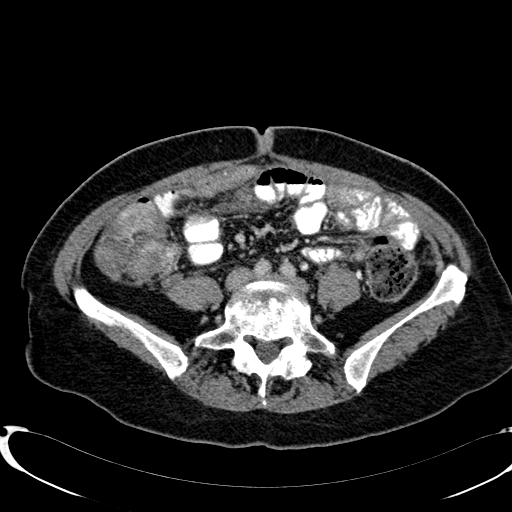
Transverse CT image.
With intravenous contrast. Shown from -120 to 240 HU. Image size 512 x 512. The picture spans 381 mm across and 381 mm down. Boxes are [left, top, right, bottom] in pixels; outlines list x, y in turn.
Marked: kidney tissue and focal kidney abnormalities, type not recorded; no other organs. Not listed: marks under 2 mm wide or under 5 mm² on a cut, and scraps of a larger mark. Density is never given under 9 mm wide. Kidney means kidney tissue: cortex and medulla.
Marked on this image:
This slice is about 3 cm below the level of the kidneys and shows no kidney.